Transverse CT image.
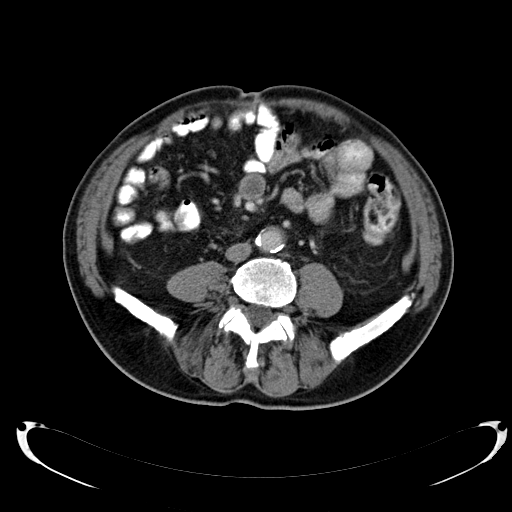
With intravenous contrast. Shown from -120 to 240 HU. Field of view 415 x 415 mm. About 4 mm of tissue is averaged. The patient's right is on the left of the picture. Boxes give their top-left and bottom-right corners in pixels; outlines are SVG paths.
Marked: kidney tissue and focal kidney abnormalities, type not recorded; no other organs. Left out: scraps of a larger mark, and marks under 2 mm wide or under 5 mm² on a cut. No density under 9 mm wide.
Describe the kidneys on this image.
This slice is less than 3 cm below the level of the kidneys and shows no kidney.